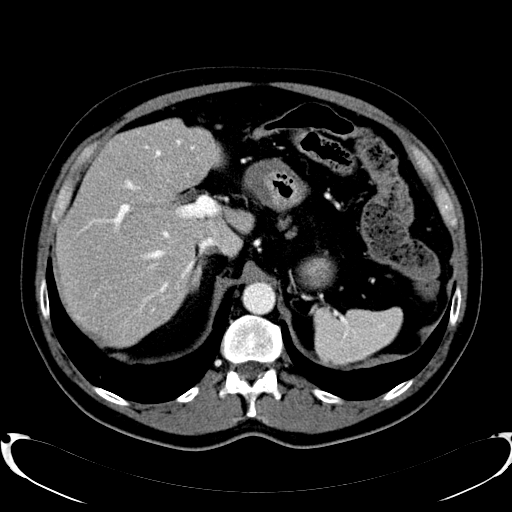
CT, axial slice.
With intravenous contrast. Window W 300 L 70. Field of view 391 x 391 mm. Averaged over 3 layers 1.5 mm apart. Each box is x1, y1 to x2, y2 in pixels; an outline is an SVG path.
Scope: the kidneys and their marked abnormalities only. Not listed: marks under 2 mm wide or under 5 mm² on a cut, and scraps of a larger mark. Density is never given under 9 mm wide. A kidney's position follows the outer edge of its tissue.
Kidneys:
No kidney is on this slice, which lies less than 3 cm above the level of the kidney.